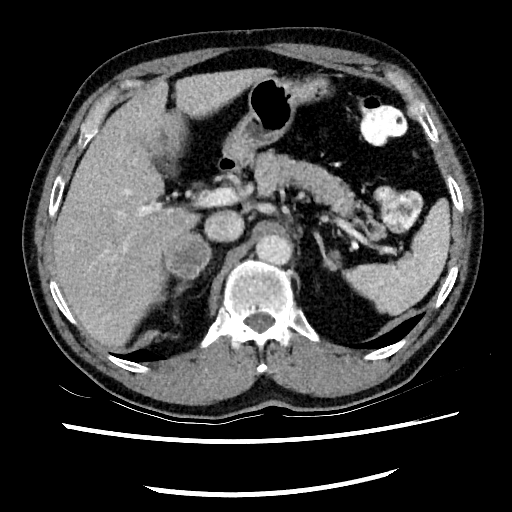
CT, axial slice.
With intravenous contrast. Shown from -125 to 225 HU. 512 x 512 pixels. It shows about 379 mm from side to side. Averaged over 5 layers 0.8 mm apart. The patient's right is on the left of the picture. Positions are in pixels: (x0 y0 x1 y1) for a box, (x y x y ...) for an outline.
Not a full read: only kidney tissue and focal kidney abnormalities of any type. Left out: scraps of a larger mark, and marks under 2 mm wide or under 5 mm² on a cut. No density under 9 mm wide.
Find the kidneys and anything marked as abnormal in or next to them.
No right kidney tissue is outlined on this cut, only the mass. This cut lies at the very end of the left kidney.
36 x 33 mm mass next to the right kidney, at (163 233 212 281); probably arising from the adrenal gland; average density 60 HU.